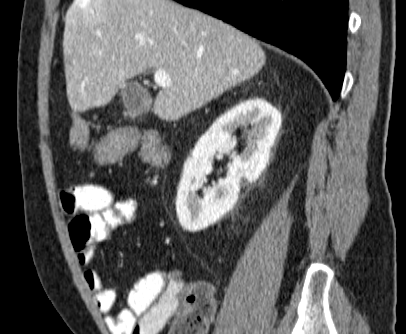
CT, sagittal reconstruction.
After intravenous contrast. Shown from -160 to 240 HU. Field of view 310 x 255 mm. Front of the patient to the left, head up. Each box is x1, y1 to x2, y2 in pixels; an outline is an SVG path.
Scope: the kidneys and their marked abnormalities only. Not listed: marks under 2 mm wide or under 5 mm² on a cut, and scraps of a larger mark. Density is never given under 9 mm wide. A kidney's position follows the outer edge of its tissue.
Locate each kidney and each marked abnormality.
Right kidney tissue: outline M252 98H262L266 100L273 108H275L281 114L279 135L277 137L275 145L270 149L272 155L267 166V169L260 179L250 185L247 183L245 177H241V190L239 192L238 202L233 210L219 222L192 234L182 228L178 216L176 214V195L179 188L180 179L183 174L184 164L201 136L212 126V124L220 116H222L225 112H227L238 104H241Z.
Lesion of the right kidney, posterior middle third, 9 x 7 mm, at x1=239 y1=176 x2=250 y2=188.